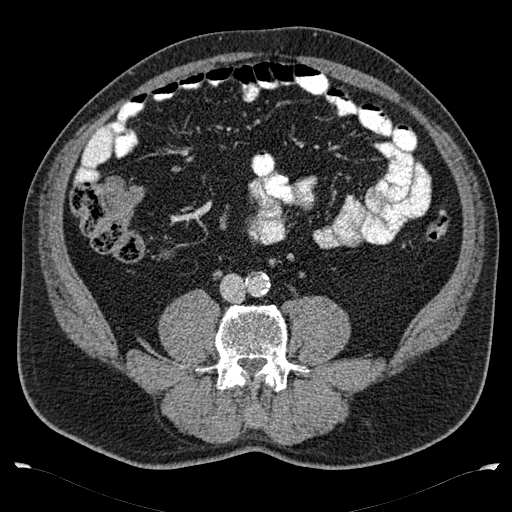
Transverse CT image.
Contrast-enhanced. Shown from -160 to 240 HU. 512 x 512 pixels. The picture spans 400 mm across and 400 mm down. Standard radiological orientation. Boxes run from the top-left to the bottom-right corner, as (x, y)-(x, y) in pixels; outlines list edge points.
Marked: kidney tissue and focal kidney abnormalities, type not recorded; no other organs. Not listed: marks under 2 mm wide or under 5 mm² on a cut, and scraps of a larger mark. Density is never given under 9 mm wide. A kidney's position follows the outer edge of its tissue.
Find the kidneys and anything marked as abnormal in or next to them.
The slice lies below the level of the kidneys, by less than 3 cm; no kidney tissue is cut.